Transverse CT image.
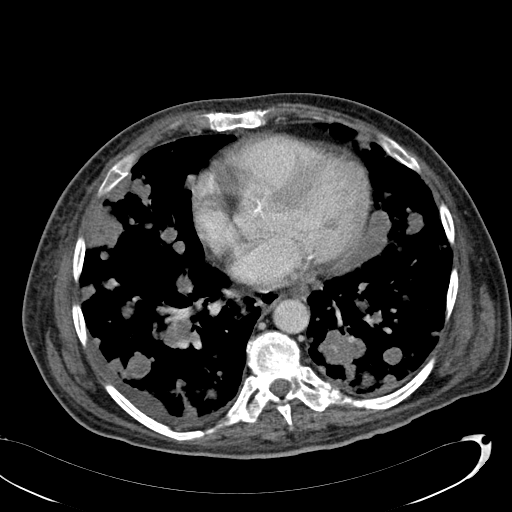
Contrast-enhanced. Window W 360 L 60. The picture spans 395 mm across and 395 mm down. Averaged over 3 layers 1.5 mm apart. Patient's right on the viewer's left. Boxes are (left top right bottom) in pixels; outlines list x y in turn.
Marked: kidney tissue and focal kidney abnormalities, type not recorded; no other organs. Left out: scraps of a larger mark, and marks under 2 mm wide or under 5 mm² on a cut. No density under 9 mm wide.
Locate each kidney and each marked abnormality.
This slice is about 8 cm above the level of the kidneys and shows no kidney.